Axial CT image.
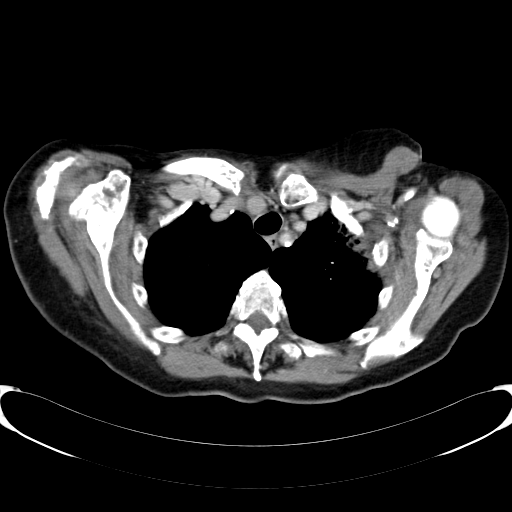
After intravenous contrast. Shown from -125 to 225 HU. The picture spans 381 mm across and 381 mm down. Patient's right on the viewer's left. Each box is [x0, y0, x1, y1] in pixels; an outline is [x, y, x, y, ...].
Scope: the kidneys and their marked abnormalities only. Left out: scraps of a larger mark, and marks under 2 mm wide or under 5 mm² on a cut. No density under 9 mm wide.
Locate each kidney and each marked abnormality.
The slice lies above the level of the kidneys, by about 17 cm; no kidney tissue is cut.